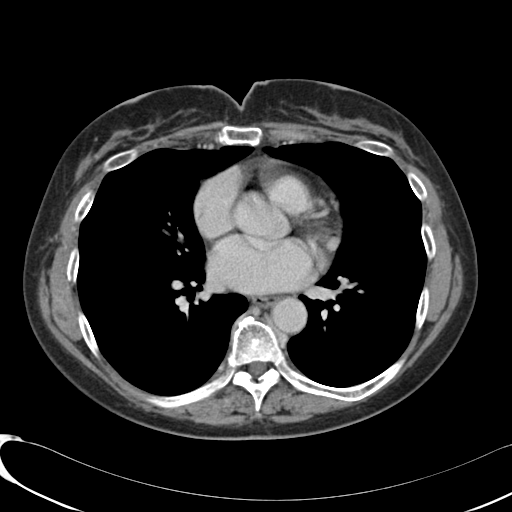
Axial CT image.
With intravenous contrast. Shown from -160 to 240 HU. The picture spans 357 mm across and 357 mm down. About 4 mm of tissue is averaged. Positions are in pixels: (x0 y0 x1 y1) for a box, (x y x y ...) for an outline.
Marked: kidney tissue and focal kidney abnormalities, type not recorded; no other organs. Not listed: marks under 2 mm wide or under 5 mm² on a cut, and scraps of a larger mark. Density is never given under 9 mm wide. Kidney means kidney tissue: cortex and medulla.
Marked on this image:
No kidney is on this slice, which lies about 11 cm above the level of the kidneys.